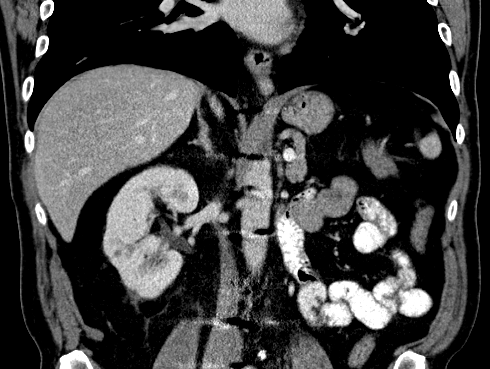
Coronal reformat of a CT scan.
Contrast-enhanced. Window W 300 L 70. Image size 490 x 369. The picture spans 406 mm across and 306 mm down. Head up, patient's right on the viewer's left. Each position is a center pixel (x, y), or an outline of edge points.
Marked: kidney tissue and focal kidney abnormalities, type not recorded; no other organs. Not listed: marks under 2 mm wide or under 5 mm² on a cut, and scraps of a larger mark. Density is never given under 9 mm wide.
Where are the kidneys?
Right kidney tissue: outline (153, 167) (170, 167) (188, 173) (196, 183) (198, 190) (198, 203) (195, 209) (190, 212) (178, 212) (173, 209) (170, 209) (165, 202) (159, 202) (148, 212) (149, 234) (152, 236) (158, 236) (162, 238) (163, 243) (166, 246) (171, 246) (177, 252) (179, 252) (182, 259) (179, 272) (165, 290) (156, 298) (148, 298) (136, 293) (125, 285) (119, 276) (117, 270) (106, 256) (104, 252) (103, 241) (107, 227) (109, 209) (124, 184) (134, 176). There is no left kidney.
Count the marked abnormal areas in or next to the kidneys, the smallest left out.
One.
5 mm abnormality of the right kidney, lateral part, at center (118, 253).